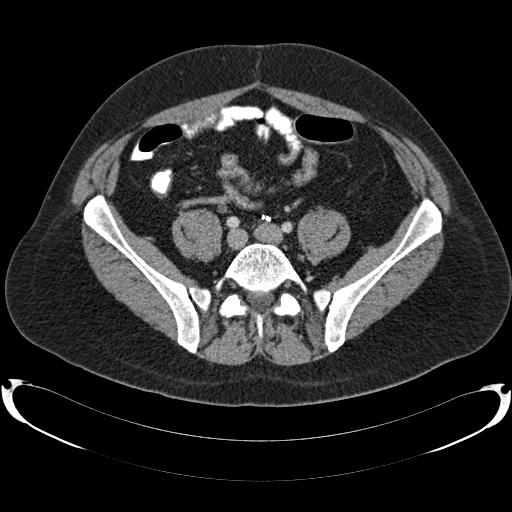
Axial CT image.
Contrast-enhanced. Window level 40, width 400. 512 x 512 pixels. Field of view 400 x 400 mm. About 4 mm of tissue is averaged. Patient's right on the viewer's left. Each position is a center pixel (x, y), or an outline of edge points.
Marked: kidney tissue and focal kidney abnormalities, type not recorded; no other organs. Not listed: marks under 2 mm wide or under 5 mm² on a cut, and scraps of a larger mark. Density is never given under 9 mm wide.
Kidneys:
No kidney is on this slice, which lies roughly 7 cm below the level of the kidneys.